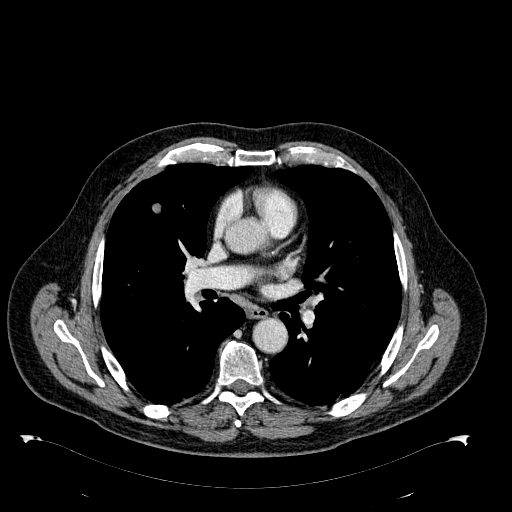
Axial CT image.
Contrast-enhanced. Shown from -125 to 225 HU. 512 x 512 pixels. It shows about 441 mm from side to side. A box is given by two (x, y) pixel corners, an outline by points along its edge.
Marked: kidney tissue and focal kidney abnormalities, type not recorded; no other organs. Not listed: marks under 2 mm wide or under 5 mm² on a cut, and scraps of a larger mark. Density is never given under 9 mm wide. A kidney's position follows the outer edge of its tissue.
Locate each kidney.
This slice is about 11 cm above the level of the kidneys and shows no kidney.
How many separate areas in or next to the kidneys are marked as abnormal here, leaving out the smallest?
None.